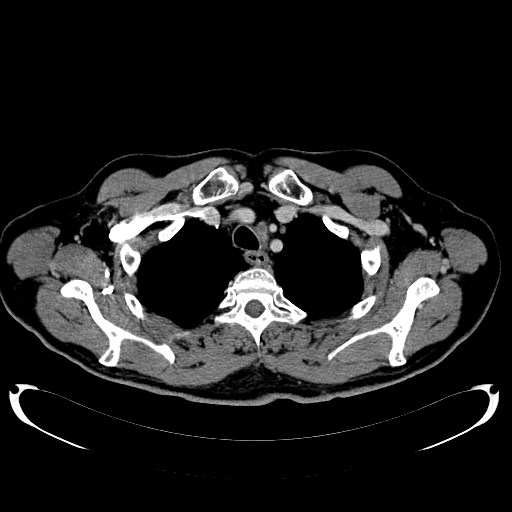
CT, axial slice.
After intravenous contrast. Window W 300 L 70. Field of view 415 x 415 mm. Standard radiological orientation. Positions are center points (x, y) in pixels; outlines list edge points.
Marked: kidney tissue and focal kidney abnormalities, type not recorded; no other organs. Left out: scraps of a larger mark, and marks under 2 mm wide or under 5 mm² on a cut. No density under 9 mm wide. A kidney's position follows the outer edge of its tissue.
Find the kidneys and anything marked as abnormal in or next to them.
This slice is roughly 22 cm above the level of the kidneys and shows no kidney.